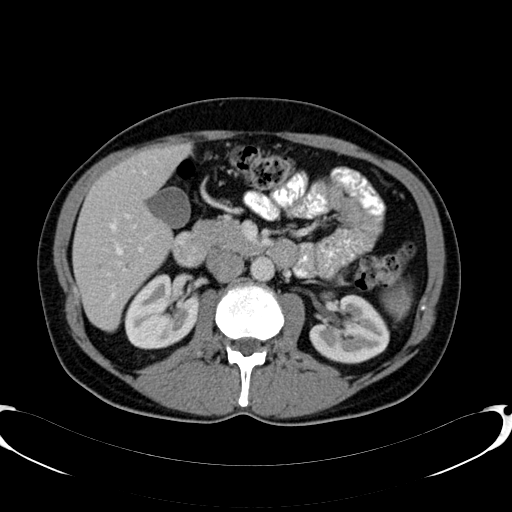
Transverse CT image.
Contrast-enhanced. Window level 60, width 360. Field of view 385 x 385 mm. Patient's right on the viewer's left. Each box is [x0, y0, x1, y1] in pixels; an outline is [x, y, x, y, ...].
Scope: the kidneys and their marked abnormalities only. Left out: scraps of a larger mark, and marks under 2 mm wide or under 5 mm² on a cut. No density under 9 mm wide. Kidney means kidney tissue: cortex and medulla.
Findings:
Right kidney tissue: outline [161, 275, 167, 275, 171, 280, 171, 299, 165, 308, 165, 313, 172, 318, 173, 317, 181, 309, 187, 299, 190, 299, 196, 292, 198, 295, 199, 303, 197, 322, 195, 323, 195, 326, 192, 329, 192, 331, 190, 329, 190, 330, 189, 334, 173, 343, 172, 345, 159, 349, 137, 348, 137, 346, 132, 345, 129, 342, 128, 337, 126, 336, 126, 314, 133, 300, 141, 292, 142, 289, 151, 281, 156, 279, 156, 277], at the level of its interpolar region. Left kidney tissue: outline [346, 295, 358, 295, 360, 298, 365, 299, 368, 303, 371, 303, 368, 305, 380, 315, 388, 329, 389, 340, 386, 349, 382, 353, 380, 352, 378, 355, 373, 356, 367, 361, 338, 362, 319, 353, 310, 339, 310, 333, 313, 327, 317, 324, 333, 325, 332, 326, 336, 329, 342, 328, 346, 330, 350, 330, 354, 326, 354, 318, 349, 314, 344, 314, 341, 312, 341, 300], at the level of its interpolar region.
No focal abnormality is marked in either kidney on this image.